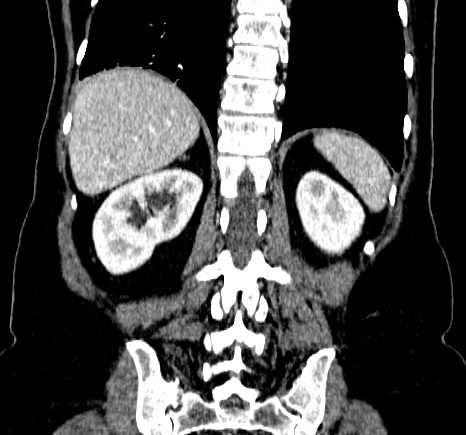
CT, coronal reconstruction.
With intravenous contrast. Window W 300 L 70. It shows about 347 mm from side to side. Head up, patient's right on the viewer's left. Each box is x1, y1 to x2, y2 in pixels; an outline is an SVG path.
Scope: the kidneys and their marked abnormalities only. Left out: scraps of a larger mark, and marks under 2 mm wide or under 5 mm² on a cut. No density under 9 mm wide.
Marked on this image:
Right kidney tissue: outline M170 169L191 171L201 179L203 184L202 193L194 207V210L188 223L173 240H168L166 242L158 244L153 249L149 259L138 268L131 272H125L123 274H114L110 272L107 270L102 261L100 260L93 240L92 226L95 221L96 214L108 196L113 191L121 187L123 184L129 183L134 179H138L143 175H154L162 171H168Z. Left kidney tissue: outline M308 171H320L328 175L331 179L341 184L358 200V202L361 204L364 210L365 217L360 235L343 252H327L311 239V237L303 227L301 215L299 213L298 205L296 203V194L298 192V187L302 177Z.
No focal abnormality is marked in either kidney on this image.